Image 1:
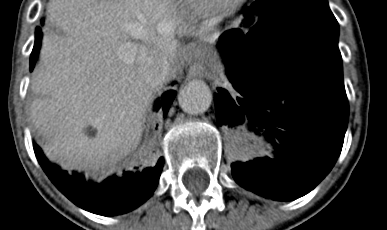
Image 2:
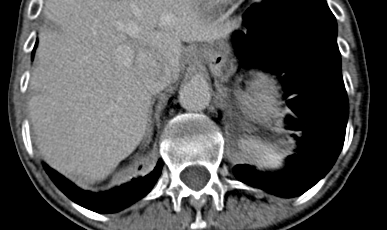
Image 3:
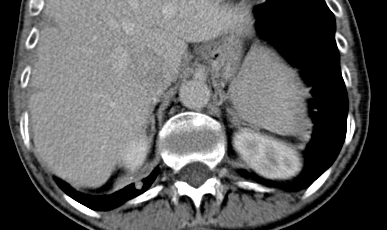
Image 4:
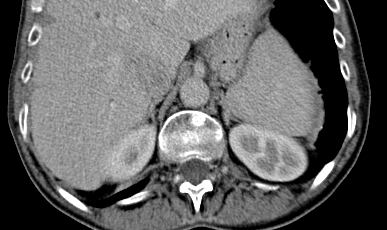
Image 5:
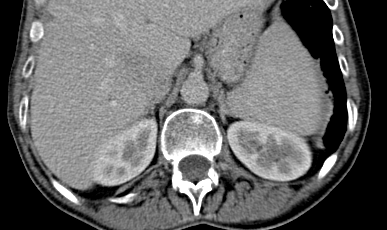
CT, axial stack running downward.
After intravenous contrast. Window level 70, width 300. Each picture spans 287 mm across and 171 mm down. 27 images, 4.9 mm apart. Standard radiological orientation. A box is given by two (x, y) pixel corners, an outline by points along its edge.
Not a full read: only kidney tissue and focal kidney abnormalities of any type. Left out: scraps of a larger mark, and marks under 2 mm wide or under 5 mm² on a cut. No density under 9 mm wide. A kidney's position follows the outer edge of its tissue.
Left kidney: first seen on image 2. The right kidney comes into view on image 3. Image 2: left kidney (258, 147)-(292, 176). No lesion is marked on images 1 to 5.
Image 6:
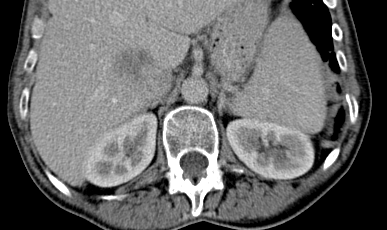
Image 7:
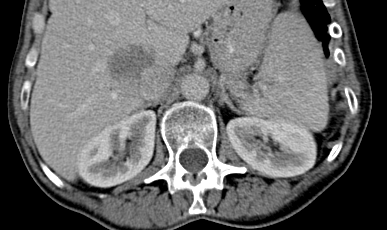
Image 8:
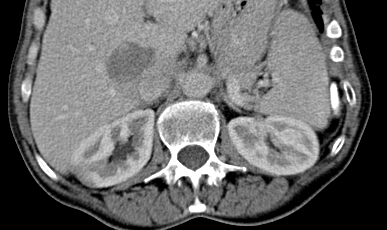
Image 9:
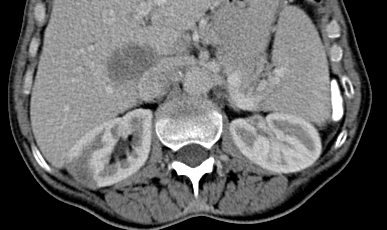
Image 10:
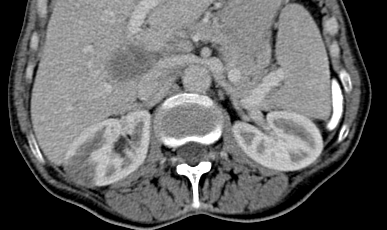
On image 10, right kidney outline (135, 109) (144, 109) (150, 113) (150, 144) (148, 145) (146, 159) (140, 165) (138, 170) (133, 172) (131, 175) (123, 179) (122, 181) (112, 183) (108, 186) (96, 186) (97, 168) (93, 161) (80, 160) (66, 163) (66, 157) (70, 144) (84, 129) (90, 127) (92, 124) (95, 124) (97, 121) (104, 119) (121, 119) (131, 110) and left kidney (231, 108)-(326, 174). A lesion on the right continues beyond image 10.
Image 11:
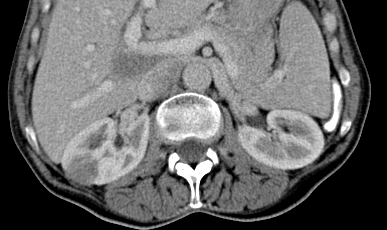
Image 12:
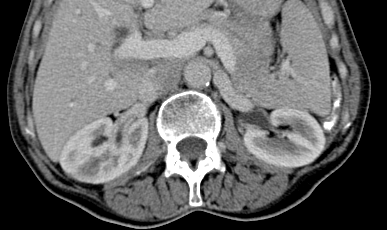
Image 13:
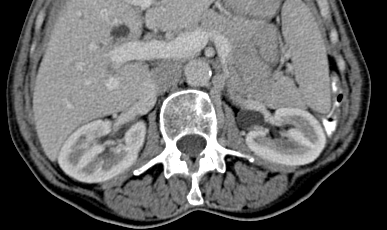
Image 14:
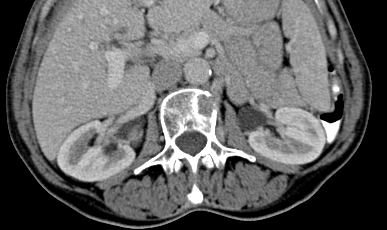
On image 12, right kidney (59, 115)-(150, 186) and left kidney (241, 107)-(328, 172). Lesion of the right kidney, lateral mid portion, 7 mm, on image 12 at (91, 140)-(102, 148). The right kidney has a lesion of 26 mm, posterolateral mid portion, seen from image 8 to 13; on image 11 it is at (64, 153)-(99, 187); about 70 HU inside, hypodense to the adjacent parenchyma (130 HU).
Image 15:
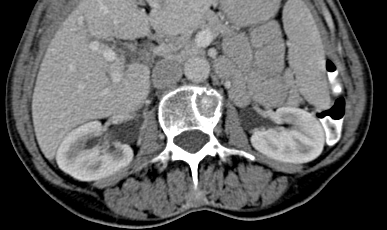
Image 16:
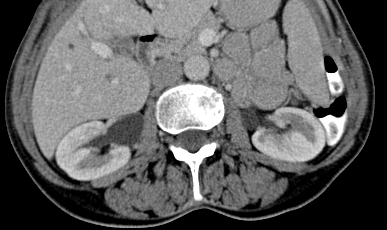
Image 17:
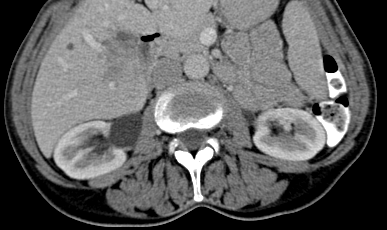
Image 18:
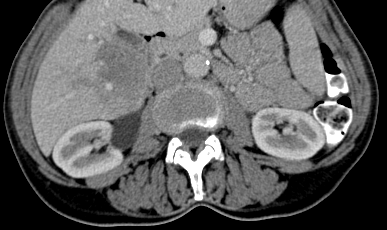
On image 16, right kidney (54, 119)-(133, 183) and left kidney (251, 105)-(328, 165). Images 15 to 18: no lesion recorded.
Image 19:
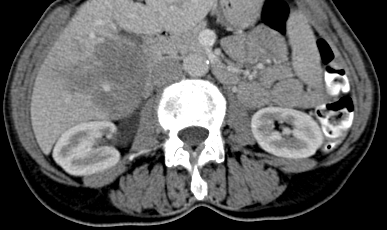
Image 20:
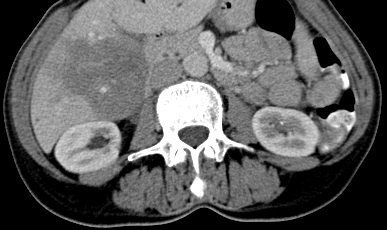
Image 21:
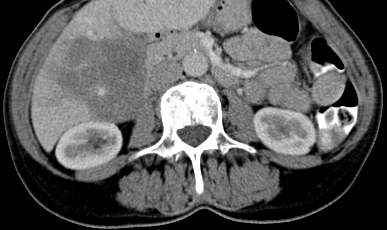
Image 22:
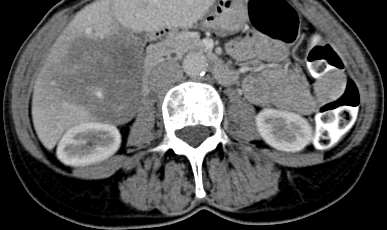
Image 19: right kidney (50, 119)-(122, 179) and left kidney (249, 105)-(324, 161). No lesion is marked on images 19 to 22.
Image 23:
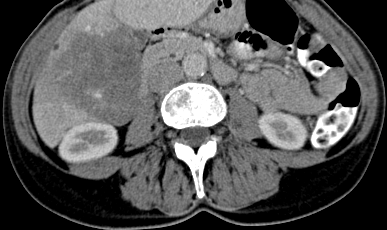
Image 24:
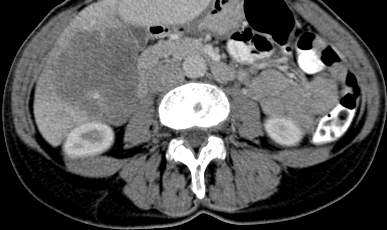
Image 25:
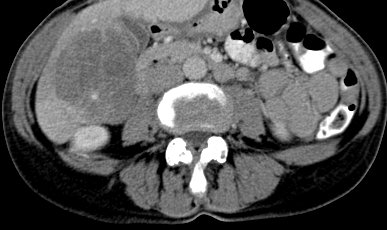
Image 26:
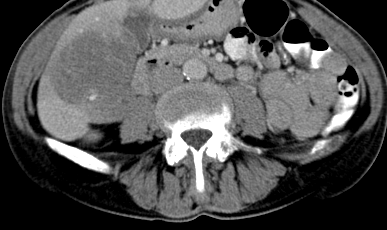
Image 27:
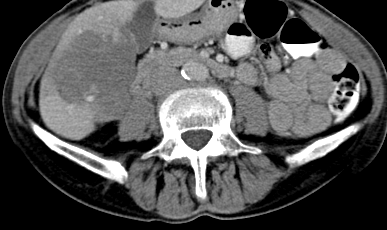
No lesion is marked on images 23 to 27. Left kidney: last seen on image 25. The right kidney ends on image 26.
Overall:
Right kidney: about 12.5 cm long, about 170 mL of kidney tissue, two marked lesions seen on these images.
Left kidney: about 12 cm long, about 180 mL of kidney tissue, no marked lesions.